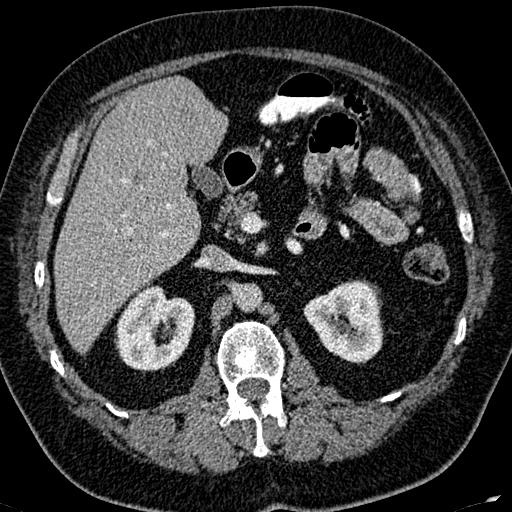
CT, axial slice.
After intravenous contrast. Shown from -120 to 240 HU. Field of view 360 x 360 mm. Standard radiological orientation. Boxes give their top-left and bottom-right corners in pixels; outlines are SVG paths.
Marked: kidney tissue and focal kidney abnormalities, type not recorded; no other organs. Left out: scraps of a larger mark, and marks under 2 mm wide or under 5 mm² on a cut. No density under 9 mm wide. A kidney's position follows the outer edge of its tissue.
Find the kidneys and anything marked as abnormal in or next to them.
Right kidney x1=115 y1=285 x2=197 y2=373. Left kidney x1=302 y1=280 x2=385 y2=365.
No lesion is recorded in either kidney on this cut.